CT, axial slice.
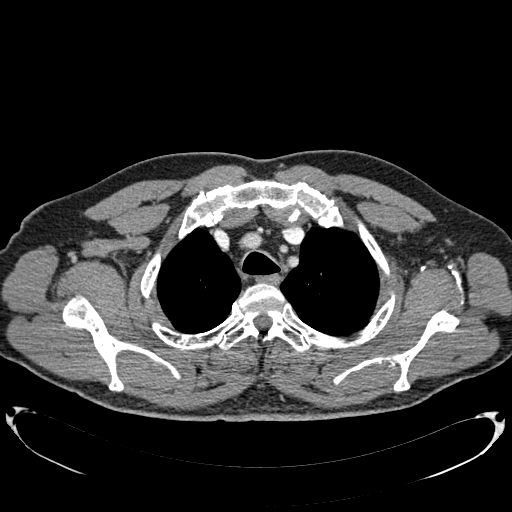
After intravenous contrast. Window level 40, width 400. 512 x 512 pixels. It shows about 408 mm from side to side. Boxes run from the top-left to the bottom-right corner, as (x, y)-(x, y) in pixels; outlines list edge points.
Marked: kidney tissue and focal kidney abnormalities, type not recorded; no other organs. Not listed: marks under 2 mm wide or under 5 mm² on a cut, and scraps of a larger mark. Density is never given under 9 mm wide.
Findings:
No kidney is on this slice, which lies roughly 27 cm above the level of the kidneys.